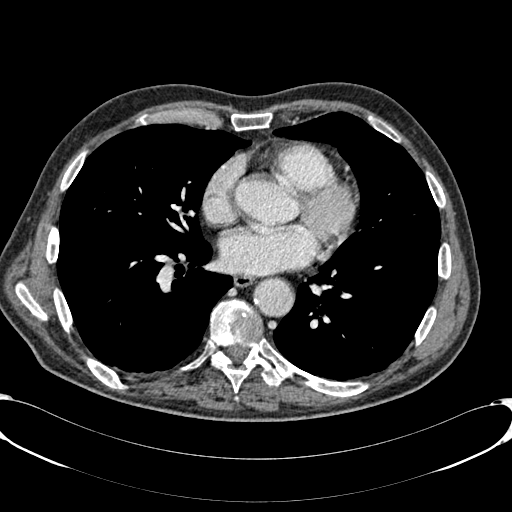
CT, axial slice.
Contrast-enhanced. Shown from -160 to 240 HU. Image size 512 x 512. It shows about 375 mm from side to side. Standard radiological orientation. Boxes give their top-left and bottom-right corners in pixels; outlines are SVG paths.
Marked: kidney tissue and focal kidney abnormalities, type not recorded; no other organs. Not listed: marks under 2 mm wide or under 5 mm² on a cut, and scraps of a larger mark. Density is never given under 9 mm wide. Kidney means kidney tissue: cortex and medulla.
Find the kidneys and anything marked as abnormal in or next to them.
No kidney is on this slice, which lies roughly 11 cm above the level of the kidneys.